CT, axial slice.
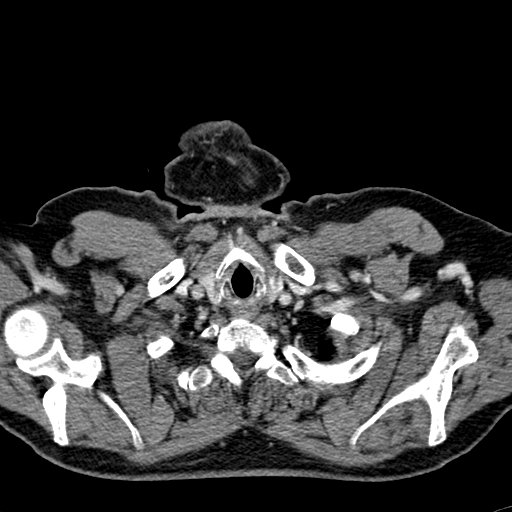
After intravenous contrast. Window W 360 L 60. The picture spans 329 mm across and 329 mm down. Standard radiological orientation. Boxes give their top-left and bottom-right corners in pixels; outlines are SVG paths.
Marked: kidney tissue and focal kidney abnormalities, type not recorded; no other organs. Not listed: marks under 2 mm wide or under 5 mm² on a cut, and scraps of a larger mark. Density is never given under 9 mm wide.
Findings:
No kidney is on this slice, which lies roughly 22 cm above the level of the kidneys.